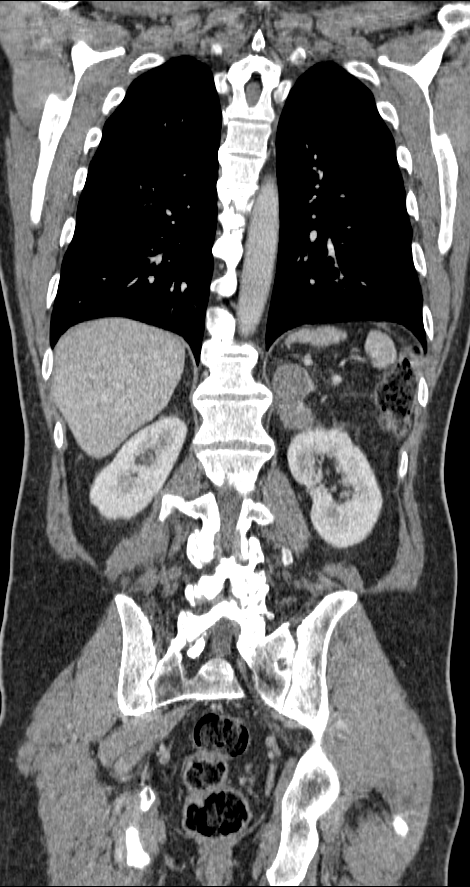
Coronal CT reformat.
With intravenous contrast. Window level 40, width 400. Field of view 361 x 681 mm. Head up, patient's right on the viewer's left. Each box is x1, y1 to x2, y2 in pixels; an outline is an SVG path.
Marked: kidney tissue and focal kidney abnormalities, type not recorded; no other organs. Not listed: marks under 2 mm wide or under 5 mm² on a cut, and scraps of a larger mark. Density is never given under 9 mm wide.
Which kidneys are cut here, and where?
Right kidney tissue: x1=89 y1=412 x2=189 y2=520. The left renal parenchyma is at x1=286 y1=426 x2=384 y2=551.
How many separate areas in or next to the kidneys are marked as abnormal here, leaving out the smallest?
None.
No focal abnormality is recorded in either kidney on this cut.